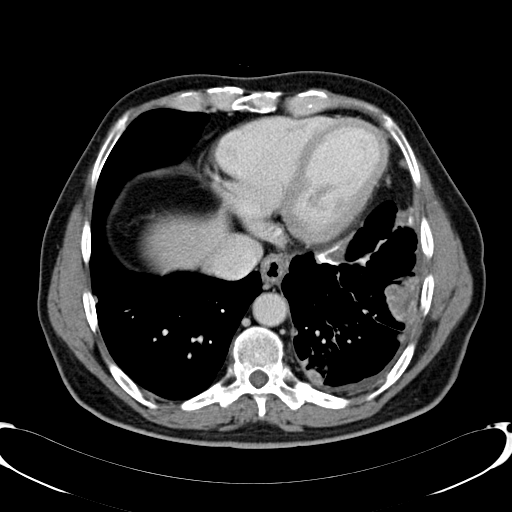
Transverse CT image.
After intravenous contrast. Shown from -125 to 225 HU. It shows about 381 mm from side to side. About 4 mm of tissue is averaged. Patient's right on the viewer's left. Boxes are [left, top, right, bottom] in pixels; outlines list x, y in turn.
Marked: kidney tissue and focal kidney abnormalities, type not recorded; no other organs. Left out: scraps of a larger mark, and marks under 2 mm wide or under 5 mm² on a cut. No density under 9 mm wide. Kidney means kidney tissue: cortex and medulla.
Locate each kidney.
No kidney is on this slice, which lies about 9 cm above the level of the kidneys.
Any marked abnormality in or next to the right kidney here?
No.
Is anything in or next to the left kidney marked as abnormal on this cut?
No.